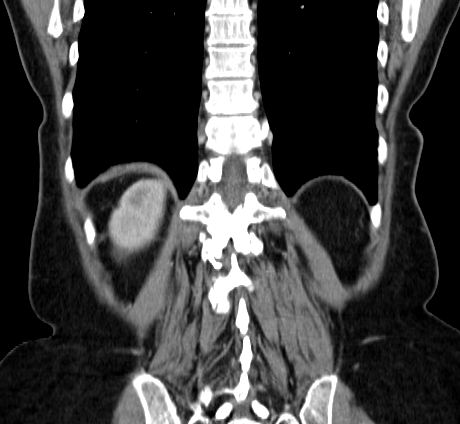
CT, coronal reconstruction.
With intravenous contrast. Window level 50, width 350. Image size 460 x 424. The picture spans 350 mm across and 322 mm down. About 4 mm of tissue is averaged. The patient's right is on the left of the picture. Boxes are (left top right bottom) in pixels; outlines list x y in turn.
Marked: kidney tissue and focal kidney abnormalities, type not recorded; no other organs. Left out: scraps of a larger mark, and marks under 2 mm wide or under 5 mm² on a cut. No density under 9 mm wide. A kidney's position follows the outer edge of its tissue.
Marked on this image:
Right kidney tissue: outline (140 181 153 181 163 187 163 212 155 238 148 245 137 251 133 251 129 256 125 257 118 250 114 252 114 240 111 231 110 219 126 191). The left kidney is not seen on this cut.
The right kidney shows no marked focal abnormality here.